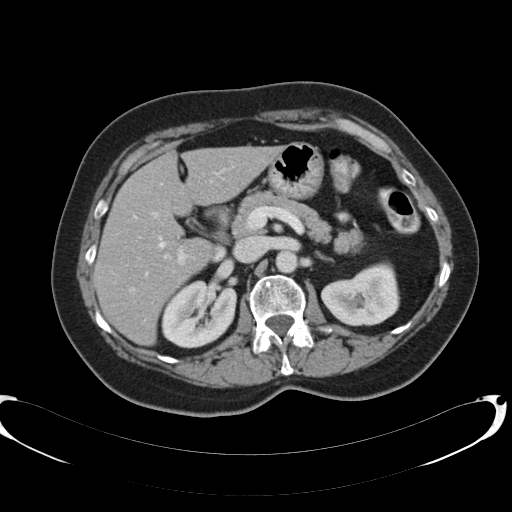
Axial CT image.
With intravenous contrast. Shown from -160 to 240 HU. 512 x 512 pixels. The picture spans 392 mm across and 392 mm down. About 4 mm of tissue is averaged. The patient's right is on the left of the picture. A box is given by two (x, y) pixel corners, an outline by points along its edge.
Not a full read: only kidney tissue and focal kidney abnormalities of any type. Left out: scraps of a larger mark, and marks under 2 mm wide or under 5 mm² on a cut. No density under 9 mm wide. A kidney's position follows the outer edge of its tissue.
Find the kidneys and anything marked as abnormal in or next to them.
Right kidney tissue: (161, 279)-(238, 350). The left renal parenchyma is at (319, 263)-(400, 328), at the level of its upper pole.
No lesion is recorded in either kidney on this cut.